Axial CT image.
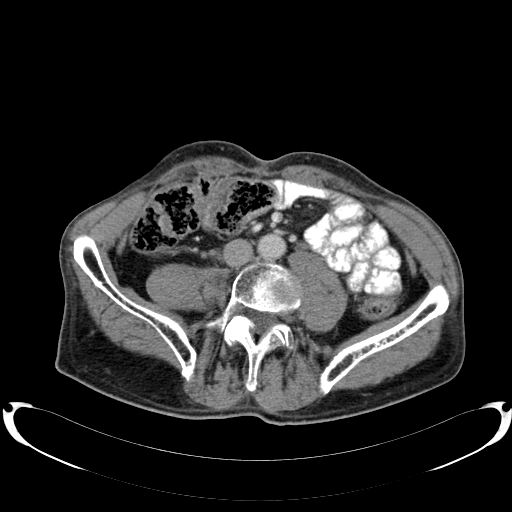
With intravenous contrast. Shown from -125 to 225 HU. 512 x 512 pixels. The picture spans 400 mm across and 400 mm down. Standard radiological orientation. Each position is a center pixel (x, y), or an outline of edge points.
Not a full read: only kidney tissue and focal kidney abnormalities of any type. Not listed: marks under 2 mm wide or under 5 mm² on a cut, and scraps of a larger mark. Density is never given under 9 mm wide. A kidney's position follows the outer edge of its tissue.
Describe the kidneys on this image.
The slice lies below the level of the kidneys, by less than 3 cm; no kidney tissue is cut.